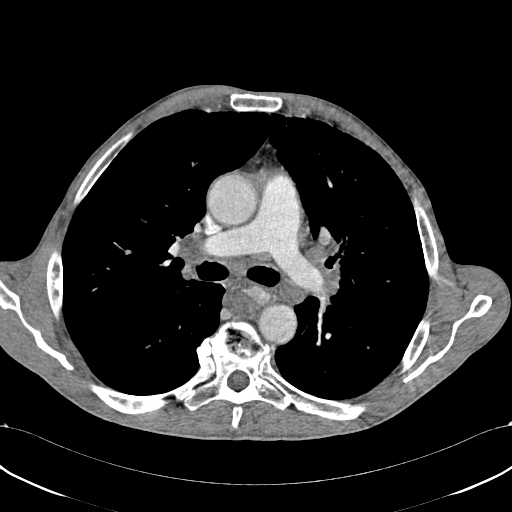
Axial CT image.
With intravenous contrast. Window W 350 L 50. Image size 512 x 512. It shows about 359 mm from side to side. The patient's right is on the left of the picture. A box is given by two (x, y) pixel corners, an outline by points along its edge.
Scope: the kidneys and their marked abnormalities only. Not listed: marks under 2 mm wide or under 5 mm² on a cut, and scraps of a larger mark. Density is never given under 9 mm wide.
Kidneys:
This slice is roughly 20 cm above the level of the kidney and shows no kidney.